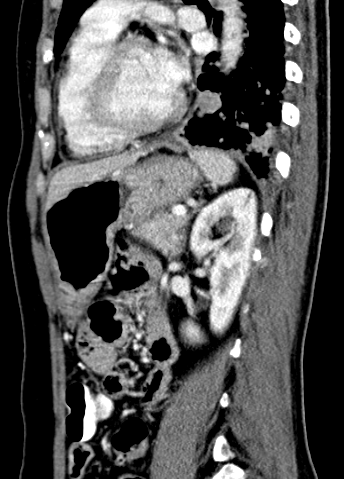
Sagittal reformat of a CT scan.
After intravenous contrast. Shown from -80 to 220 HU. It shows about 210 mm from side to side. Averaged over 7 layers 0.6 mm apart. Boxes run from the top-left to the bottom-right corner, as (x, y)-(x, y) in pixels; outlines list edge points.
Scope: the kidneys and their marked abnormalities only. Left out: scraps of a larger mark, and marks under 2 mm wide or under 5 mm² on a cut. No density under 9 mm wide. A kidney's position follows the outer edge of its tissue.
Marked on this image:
Left kidney tissue: in two parts, (181, 321)-(202, 343) and outline (236, 188) (247, 188) (251, 191) (248, 197) (249, 198) (251, 195) (254, 195) (256, 199) (256, 228) (254, 234) (253, 247) (248, 260) (246, 279) (241, 298) (234, 312) (232, 320) (226, 329) (220, 333) (216, 333) (210, 325) (211, 287) (209, 274) (213, 270) (211, 266) (214, 262) (214, 260) (211, 256) (207, 254) (196, 254) (193, 252) (191, 248) (191, 232) (198, 214) (205, 206) (213, 201) (219, 195).
Left renal focal lesion, at (246, 193)-(253, 200); smaller than 5 mm in this plane.